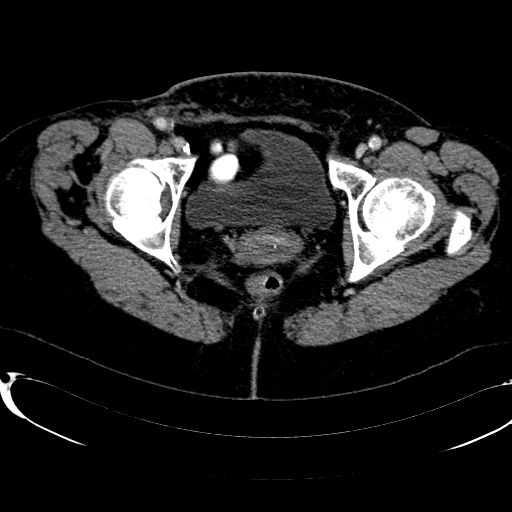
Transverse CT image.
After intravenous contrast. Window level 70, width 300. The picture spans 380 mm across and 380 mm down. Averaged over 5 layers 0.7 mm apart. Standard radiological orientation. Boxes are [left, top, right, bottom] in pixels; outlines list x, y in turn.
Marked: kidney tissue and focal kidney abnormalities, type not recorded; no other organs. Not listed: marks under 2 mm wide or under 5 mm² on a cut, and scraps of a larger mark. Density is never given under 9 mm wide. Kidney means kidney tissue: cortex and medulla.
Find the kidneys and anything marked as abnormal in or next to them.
No kidney is on this slice, which lies roughly 13 cm below the level of the kidneys.